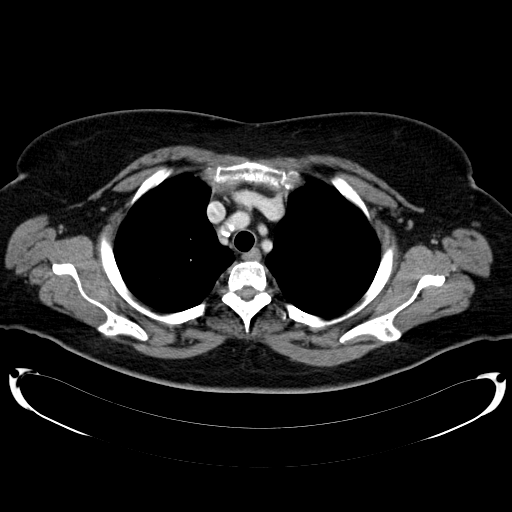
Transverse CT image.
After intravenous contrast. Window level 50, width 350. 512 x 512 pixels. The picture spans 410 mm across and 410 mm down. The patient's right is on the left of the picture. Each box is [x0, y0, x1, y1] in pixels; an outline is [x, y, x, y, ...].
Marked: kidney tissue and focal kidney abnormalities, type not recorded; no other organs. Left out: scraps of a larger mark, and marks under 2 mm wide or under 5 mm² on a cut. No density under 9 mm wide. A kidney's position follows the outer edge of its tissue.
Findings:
No kidney is on this slice, which lies about 28 cm above the level of the kidney.